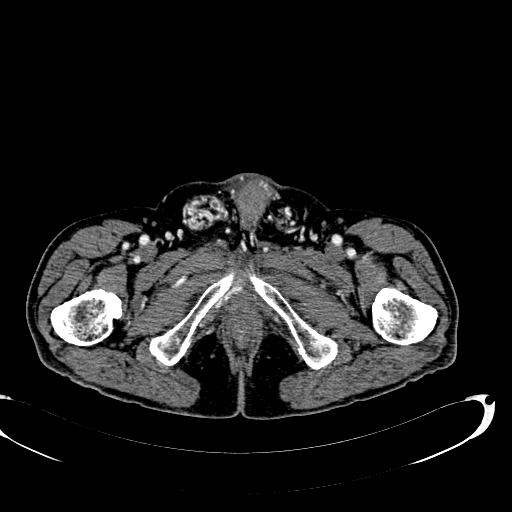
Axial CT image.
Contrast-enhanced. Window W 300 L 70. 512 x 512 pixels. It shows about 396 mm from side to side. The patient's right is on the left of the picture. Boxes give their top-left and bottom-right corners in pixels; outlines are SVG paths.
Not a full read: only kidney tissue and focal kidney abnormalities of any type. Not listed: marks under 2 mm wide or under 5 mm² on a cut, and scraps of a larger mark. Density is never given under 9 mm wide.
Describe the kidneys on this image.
No kidney is on this slice, which lies about 21 cm below the level of the kidney.